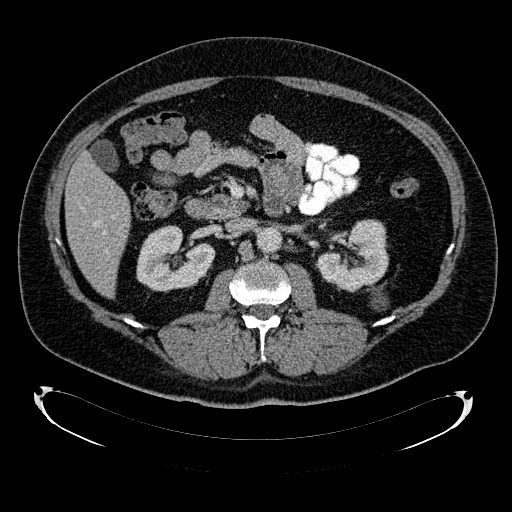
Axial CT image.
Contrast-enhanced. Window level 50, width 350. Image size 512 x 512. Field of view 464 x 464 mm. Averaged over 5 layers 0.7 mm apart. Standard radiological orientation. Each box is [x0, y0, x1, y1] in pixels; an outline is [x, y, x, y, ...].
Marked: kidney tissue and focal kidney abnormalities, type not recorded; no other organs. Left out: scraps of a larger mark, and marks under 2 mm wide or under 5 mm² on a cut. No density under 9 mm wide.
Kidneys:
Right kidney tissue: outline [169, 226, 176, 226, 179, 228, 182, 235, 182, 244, 179, 252, 176, 254, 168, 253, 164, 258, 165, 263, 168, 264, 171, 268, 180, 269, 187, 261, 188, 251, 198, 245, 210, 246, 215, 251, 215, 257, 214, 260, 211, 262, 210, 267, 205, 275, 193, 286, 189, 286, 182, 289, 171, 289, 168, 291, 153, 290, 148, 288, 139, 280, 137, 275, 137, 262, 139, 259, 141, 248, 146, 239, 155, 231]; the slice crosses its interpolar region. Left kidney tissue: outline [365, 219, 378, 220, 384, 226, 386, 230, 385, 246, 389, 257, 389, 263, 386, 272, 374, 286, 363, 285, 360, 289, 351, 292, 326, 281, 322, 276, 321, 271, 317, 267, 317, 261, 325, 253, 339, 253, 342, 257, 340, 262, 348, 268, 353, 268, 362, 265, 365, 262, 365, 259, 363, 256, 358, 255, 359, 248, 351, 239, 351, 229, 357, 221].
- 2.1 x 1.5 cm abnormality of the left kidney, posterior part, at [371, 287, 389, 312]; mean about -5 HU, close to water in density.
No abnormality is recorded in the right kidney on this cut.